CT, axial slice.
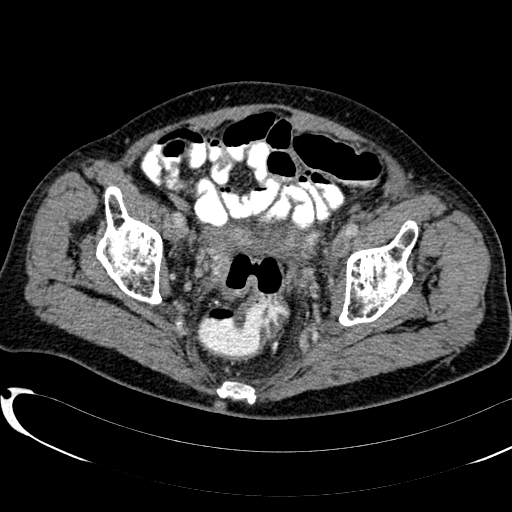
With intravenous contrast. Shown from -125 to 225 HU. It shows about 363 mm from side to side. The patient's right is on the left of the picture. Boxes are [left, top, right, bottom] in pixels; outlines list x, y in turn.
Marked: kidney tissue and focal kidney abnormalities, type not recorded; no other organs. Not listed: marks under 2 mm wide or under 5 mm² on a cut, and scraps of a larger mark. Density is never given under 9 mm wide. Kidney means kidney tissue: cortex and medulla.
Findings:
This slice is about 9 cm below the level of the kidneys and shows no kidney.